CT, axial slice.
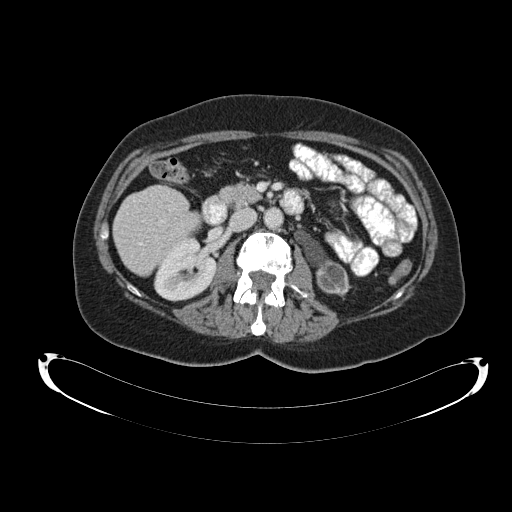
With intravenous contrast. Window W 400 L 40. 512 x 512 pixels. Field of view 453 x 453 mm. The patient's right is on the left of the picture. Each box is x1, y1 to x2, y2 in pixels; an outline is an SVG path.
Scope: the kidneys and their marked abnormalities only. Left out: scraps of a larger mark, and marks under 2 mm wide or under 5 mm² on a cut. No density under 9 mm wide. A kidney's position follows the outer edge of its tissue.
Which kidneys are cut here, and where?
The right renal parenchyma is at x1=153 y1=236 x2=218 y2=303. Left kidney x1=314 y1=261 x2=351 y2=297, cut through its lower third.
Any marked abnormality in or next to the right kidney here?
No. The right kidney shows no marked focal lesion here.
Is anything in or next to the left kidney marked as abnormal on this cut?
No. No focal lesion is recorded in the left kidney on this cut.